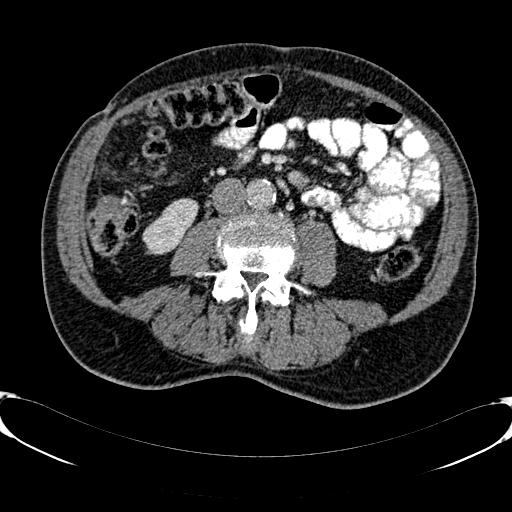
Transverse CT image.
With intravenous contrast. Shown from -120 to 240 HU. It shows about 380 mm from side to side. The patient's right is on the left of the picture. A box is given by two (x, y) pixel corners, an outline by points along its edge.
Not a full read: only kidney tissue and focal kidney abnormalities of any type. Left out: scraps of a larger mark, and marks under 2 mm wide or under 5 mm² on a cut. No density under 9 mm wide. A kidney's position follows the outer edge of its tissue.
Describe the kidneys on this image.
Right kidney (143, 196)-(201, 255), at the level of its lower pole. The left kidney is not seen on this cut.
No abnormality is recorded in the right kidney on this cut.